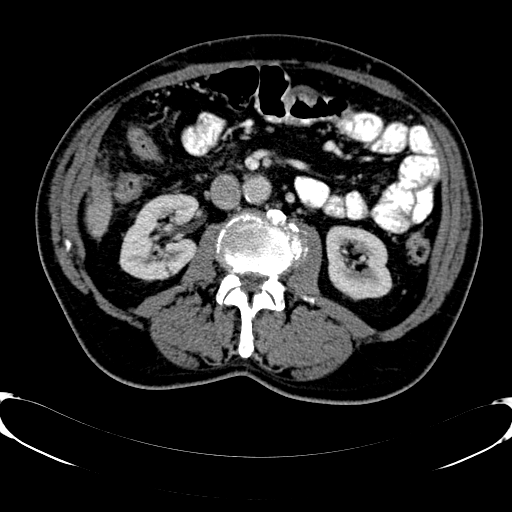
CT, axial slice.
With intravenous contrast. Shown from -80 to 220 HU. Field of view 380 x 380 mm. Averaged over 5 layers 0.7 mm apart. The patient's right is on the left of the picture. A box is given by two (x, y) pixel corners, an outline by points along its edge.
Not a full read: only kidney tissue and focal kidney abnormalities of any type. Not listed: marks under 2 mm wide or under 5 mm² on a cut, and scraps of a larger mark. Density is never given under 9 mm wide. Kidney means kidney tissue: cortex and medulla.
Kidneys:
Right kidney (118, 192)-(200, 283); the slice crosses its interpolar region. Left kidney (325, 223)-(394, 301).
Right renal abnormality, at (129, 212)-(139, 218); only its edge is cut here. Abnormality of the right kidney, at (165, 266)-(170, 273); seen only at its margin on this cut.
No abnormality is recorded in the left kidney on this cut.
Impression: two marked abnormalities on this image.